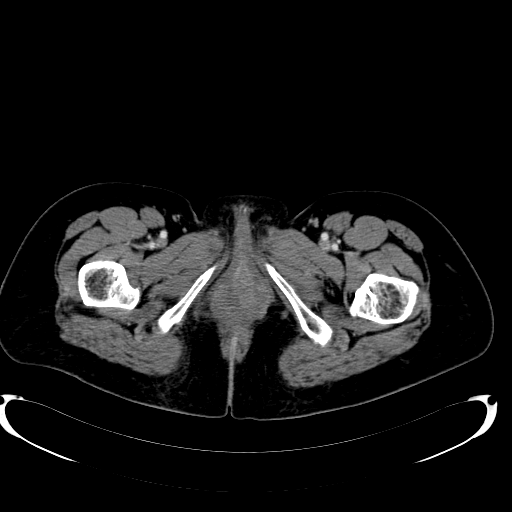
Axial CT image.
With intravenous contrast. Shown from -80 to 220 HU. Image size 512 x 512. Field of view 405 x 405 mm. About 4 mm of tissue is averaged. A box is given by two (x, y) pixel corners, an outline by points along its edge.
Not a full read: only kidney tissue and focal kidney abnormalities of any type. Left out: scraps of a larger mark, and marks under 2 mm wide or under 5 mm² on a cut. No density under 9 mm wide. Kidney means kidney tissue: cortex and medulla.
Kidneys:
The slice lies below the level of the kidney, by about 23 cm; no kidney tissue is cut.